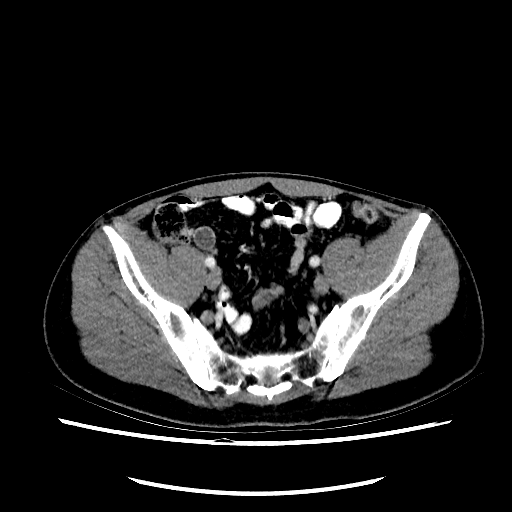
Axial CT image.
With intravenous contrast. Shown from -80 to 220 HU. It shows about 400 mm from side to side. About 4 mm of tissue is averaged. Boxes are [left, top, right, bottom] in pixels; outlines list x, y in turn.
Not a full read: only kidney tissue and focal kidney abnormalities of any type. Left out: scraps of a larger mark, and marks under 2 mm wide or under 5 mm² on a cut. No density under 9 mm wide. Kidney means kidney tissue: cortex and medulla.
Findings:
This slice is about 11 cm below the level of the kidneys and shows no kidney.